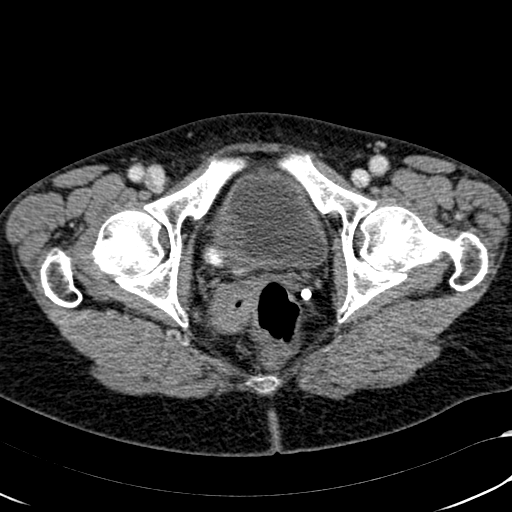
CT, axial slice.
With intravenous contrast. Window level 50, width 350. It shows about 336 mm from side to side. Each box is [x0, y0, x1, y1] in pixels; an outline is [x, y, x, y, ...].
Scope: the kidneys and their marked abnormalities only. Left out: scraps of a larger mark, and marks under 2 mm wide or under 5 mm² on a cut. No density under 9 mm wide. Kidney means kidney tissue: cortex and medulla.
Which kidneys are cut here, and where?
The slice lies below the level of the kidneys, by about 16 cm; no kidney tissue is cut.
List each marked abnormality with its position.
None.